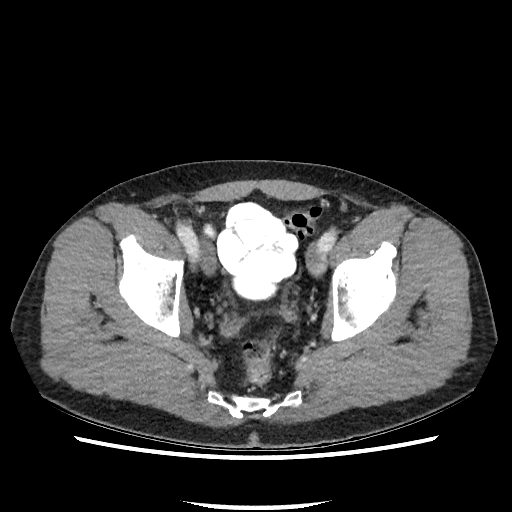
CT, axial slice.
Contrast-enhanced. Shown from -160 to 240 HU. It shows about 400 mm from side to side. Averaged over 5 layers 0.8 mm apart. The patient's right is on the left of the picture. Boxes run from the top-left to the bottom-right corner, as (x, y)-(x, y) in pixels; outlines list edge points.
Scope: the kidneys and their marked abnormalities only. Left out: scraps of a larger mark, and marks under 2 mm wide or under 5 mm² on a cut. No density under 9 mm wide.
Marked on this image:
The slice lies below the level of the kidneys, by roughly 16 cm; no kidney tissue is cut.